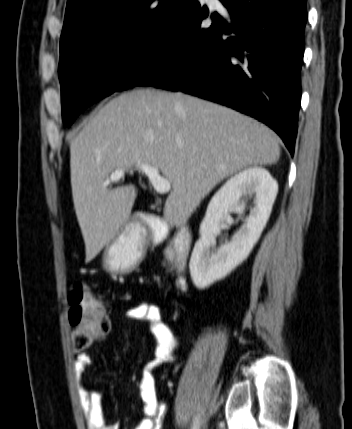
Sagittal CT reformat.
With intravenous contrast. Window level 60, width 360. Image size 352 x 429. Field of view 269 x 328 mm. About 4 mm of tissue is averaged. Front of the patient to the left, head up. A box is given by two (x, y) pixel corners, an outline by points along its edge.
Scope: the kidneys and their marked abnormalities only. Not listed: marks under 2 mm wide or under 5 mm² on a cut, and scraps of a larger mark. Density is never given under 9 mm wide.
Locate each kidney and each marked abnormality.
Right kidney tissue: outline (252, 168) (263, 169) (268, 172) (277, 182) (277, 196) (272, 206) (272, 211) (268, 218) (267, 224) (263, 229) (262, 234) (251, 253) (241, 264) (225, 277) (214, 282) (208, 287) (199, 288) (194, 284) (191, 277) (189, 263) (196, 242) (199, 239) (201, 225) (207, 214) (208, 206) (213, 196) (227, 181) (239, 173).
No lesion is recorded in the right kidney on this cut.